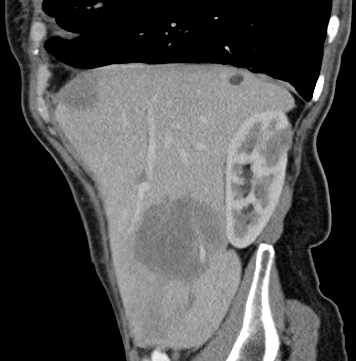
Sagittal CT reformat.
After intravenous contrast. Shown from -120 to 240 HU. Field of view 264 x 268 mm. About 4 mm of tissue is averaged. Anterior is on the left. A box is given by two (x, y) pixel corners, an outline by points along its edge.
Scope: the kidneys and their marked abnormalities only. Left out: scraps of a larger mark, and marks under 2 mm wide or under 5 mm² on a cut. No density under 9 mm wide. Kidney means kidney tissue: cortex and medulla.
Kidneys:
Right kidney tissue: outline (265, 111) (279, 111) (285, 114) (290, 124) (286, 128) (278, 130) (271, 134) (266, 134) (264, 136) (265, 144) (259, 147) (262, 152) (265, 154) (266, 162) (269, 166) (271, 167) (279, 157) (279, 154) (288, 152) (281, 198) (275, 208) (274, 213) (267, 222) (260, 235) (250, 245) (245, 248) (236, 248) (229, 241) (227, 234) (226, 169) (228, 162) (228, 147) (233, 135) (248, 118) (254, 114) (259, 114).
Right renal abnormality, at (247, 148)-(253, 153); seen only at its margin on this cut. The right kidney has an abnormality of 3.4 x 2.2 cm, posterior part, outline (287, 125) (291, 125) (292, 132) (294, 134) (292, 139) (292, 145) (288, 148) (287, 152) (283, 153) (279, 156) (279, 158) (273, 167) (268, 166) (266, 163) (265, 156) (262, 154) (259, 149) (260, 145) (264, 144) (264, 134) (272, 133) (279, 129) (286, 127); average density 65 HU, hypodense to the adjacent parenchyma (120 HU).
Summary: two marked abnormalities.